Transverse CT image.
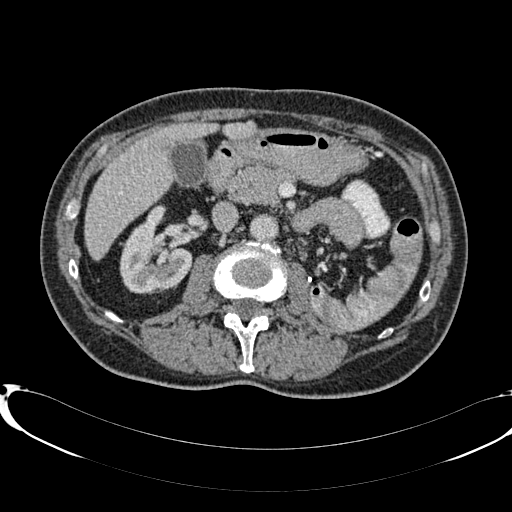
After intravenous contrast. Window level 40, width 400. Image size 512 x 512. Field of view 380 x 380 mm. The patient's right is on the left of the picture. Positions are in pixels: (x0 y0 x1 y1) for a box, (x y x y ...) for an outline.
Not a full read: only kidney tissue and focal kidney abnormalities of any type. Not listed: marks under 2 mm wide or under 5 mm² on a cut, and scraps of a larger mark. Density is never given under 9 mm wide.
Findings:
The right renal parenchyma is at (119 204 195 296), at the level of its upper pole. There is no left kidney.
No abnormality is recorded in the right kidney on this cut.